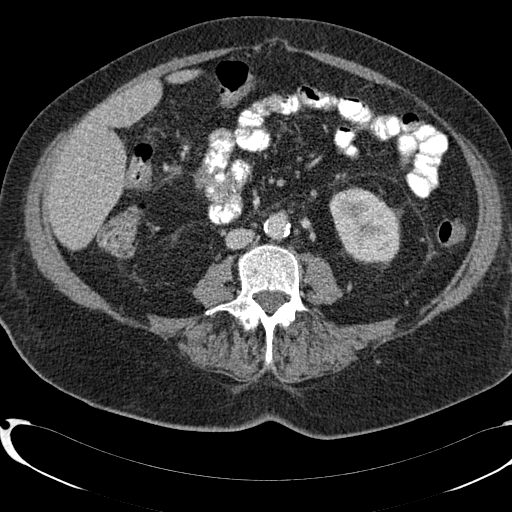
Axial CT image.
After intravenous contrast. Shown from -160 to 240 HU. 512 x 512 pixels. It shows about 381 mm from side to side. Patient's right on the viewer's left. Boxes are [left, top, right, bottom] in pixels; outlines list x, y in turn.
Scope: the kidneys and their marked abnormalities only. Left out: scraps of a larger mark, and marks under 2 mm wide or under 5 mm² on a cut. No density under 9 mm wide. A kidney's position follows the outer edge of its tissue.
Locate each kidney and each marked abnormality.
This cut lies at the very end of the right kidney. Left kidney tissue: outline [351, 188, 360, 188, 364, 189, 365, 191, 371, 192, 372, 194, 378, 196, 381, 200, 383, 200, 387, 204, 387, 206, 390, 207, 394, 212, 395, 217, 400, 224, 402, 241, 400, 242, 400, 249, 398, 255, 390, 263, 357, 261, 344, 249, 343, 243, 341, 242, 339, 235, 337, 234, 335, 223, 333, 222, 331, 212, 331, 200, 333, 196, 338, 194, 339, 192, 346, 191, 347, 189].